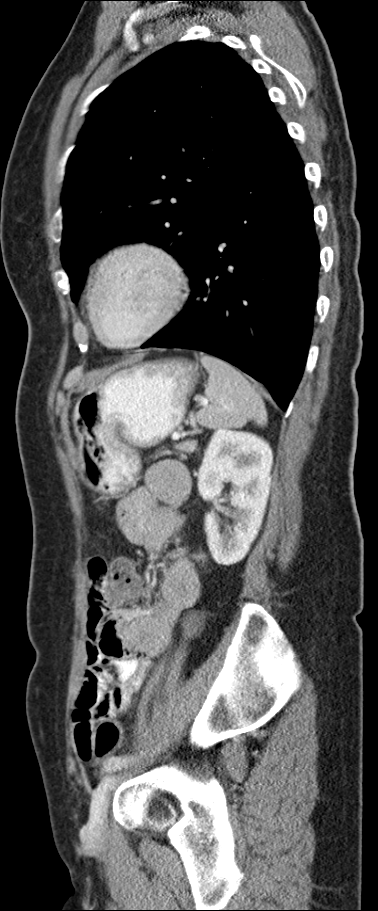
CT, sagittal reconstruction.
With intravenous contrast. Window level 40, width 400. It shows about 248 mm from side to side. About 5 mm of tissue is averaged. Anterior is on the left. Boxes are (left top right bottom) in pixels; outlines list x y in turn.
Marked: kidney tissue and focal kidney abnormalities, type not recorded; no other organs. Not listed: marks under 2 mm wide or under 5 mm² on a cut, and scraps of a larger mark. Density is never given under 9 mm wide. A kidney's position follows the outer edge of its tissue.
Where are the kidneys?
Left kidney tissue: (195 427 275 567).
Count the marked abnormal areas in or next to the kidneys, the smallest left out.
None.
The left kidney shows no marked lesion here.